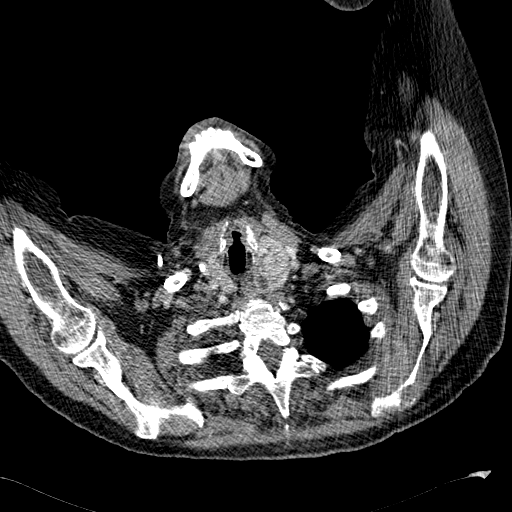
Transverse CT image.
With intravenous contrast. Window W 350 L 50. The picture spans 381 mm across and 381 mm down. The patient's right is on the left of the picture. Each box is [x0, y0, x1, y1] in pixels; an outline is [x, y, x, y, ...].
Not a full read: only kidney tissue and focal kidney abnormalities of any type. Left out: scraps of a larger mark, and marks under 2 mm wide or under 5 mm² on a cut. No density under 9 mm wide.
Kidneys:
No kidney is on this slice, which lies roughly 20 cm above the level of the kidneys.